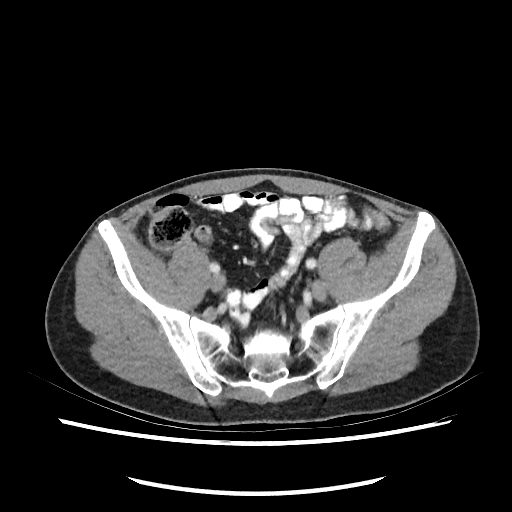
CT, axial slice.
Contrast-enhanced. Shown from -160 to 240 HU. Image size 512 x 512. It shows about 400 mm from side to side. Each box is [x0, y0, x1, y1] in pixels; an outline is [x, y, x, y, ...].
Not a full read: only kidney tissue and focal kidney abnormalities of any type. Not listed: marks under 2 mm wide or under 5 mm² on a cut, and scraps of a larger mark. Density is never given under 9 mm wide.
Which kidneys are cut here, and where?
The slice lies below the level of the kidneys, by roughly 10 cm; no kidney tissue is cut.
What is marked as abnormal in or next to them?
None.